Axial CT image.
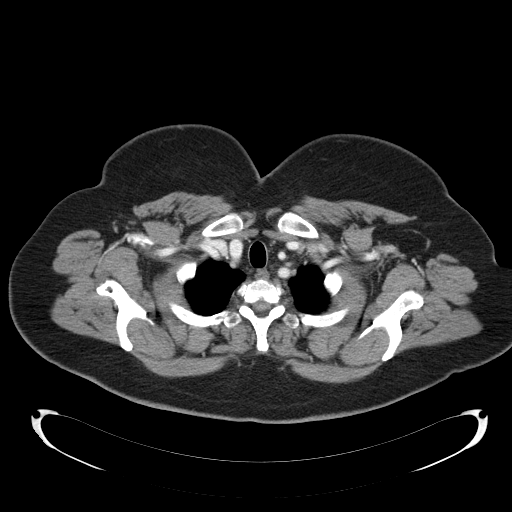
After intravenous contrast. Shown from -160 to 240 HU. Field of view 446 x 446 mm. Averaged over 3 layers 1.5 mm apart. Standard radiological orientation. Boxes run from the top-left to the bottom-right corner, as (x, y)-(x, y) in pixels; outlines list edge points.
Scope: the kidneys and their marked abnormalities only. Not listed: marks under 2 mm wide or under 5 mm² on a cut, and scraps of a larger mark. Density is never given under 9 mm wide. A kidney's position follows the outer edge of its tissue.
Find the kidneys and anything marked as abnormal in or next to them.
The slice lies above the level of the kidneys, by about 25 cm; no kidney tissue is cut.